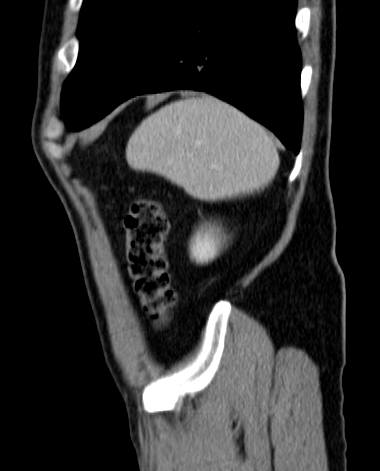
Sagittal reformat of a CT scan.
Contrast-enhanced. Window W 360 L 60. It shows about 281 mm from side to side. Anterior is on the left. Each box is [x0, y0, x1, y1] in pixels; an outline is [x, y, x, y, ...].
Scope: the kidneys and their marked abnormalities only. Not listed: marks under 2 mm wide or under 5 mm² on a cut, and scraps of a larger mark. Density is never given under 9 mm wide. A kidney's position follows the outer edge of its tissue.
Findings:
Left kidney tissue: outline [202, 228, 216, 228, 219, 236, 219, 243, 220, 244, 220, 249, 217, 256, 213, 260, 206, 263, 197, 262, 192, 257, 190, 253, 190, 244, 196, 232].
The left kidney shows no marked abnormality here.